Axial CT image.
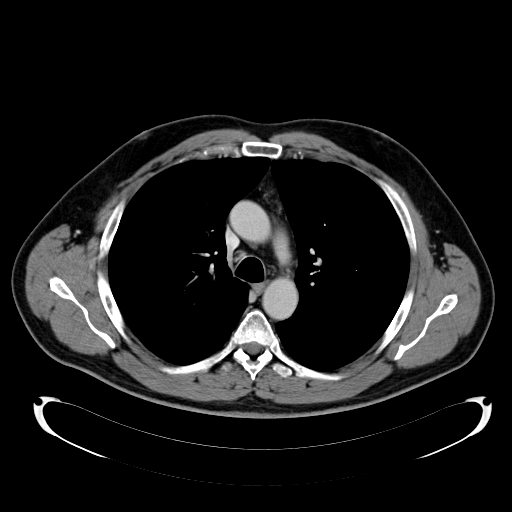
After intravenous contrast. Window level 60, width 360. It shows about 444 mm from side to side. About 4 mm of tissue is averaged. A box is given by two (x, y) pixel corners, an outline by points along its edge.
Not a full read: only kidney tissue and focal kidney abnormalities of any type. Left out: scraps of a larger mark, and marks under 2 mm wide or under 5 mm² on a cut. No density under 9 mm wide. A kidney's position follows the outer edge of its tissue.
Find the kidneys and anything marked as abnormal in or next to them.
The slice lies above the level of the kidneys, by roughly 20 cm; no kidney tissue is cut.